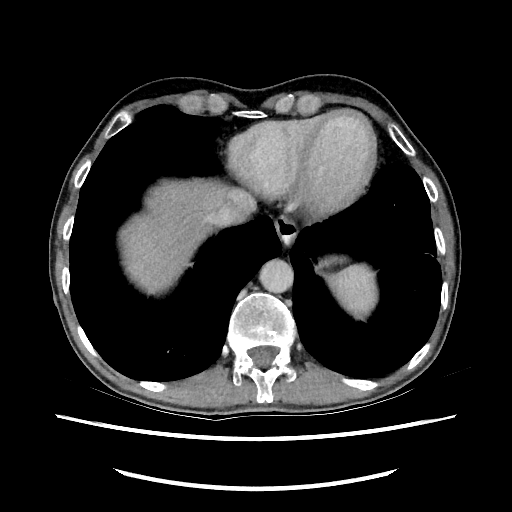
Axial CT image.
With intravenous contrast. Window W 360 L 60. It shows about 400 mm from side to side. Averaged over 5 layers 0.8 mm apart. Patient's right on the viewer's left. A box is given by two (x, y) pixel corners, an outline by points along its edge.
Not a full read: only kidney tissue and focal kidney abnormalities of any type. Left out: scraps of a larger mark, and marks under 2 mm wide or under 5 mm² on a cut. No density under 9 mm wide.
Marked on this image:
The slice lies above the level of the kidneys, by less than 3 cm; no kidney tissue is cut.